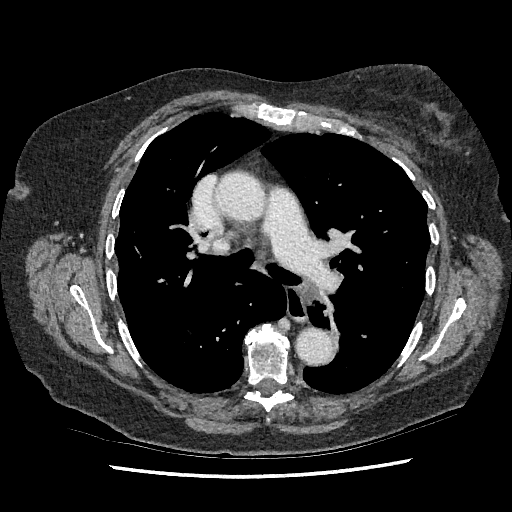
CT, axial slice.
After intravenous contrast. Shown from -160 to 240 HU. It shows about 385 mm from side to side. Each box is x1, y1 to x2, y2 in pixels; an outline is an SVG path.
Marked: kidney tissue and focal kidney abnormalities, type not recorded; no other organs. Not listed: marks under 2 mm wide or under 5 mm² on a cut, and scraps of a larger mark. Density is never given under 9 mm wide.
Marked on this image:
No kidney is on this slice, which lies about 11 cm above the level of the kidneys.